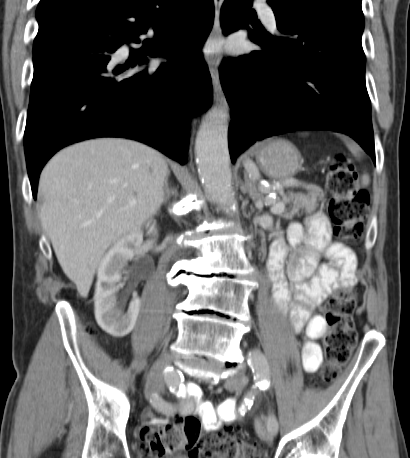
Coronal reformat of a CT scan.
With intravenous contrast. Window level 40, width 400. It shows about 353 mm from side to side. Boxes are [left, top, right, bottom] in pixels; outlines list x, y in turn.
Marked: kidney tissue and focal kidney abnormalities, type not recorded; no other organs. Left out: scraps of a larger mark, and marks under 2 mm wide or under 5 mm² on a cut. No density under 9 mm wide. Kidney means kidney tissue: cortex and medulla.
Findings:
Right kidney tissue: outline [133, 228, 139, 228, 142, 231, 143, 241, 134, 252, 133, 258, 127, 264, 126, 268, 122, 273, 119, 281, 121, 287, 118, 292, 117, 298, 119, 304, 125, 310, 126, 310, 135, 294, 140, 298, 140, 310, 133, 331, 126, 336, 117, 338, 104, 331, 103, 328, 97, 323, 95, 317, 95, 294, 98, 277, 97, 270, 100, 261, 106, 253, 119, 239, 126, 235]. The left kidney is not seen on this cut.
The right kidney has a focal abnormality of 7 by 4 mm, at [99, 281, 109, 287].